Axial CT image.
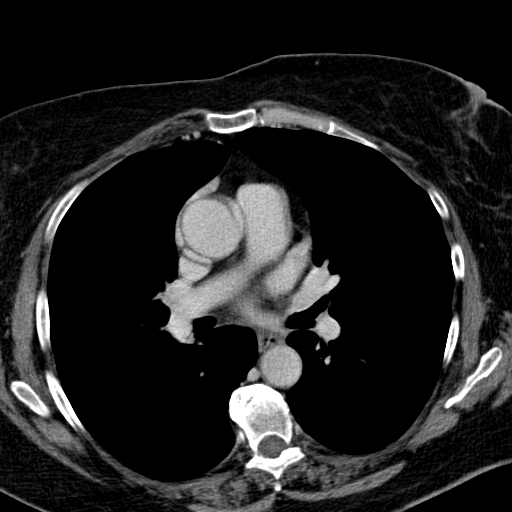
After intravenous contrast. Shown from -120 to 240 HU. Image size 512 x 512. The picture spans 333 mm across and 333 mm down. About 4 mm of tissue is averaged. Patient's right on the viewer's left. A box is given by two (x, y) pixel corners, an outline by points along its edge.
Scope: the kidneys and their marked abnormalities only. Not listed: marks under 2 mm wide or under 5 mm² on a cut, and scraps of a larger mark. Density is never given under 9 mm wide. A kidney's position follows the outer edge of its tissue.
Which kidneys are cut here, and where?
This slice is about 13 cm above the level of the kidneys and shows no kidney.
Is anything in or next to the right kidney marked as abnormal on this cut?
No.
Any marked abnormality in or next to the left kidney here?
No.